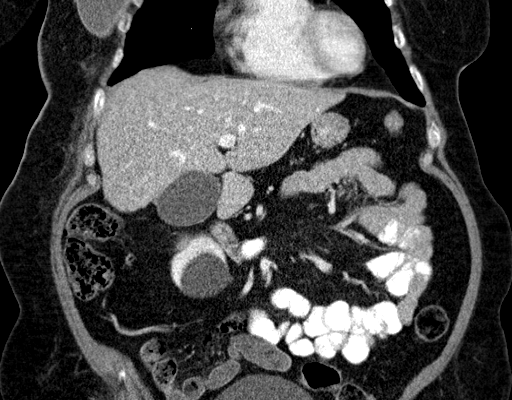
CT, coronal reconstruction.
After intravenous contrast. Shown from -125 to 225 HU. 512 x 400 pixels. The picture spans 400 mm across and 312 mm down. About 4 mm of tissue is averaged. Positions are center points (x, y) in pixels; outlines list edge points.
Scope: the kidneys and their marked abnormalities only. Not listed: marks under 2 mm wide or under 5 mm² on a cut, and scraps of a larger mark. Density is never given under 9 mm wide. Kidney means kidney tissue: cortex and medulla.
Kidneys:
Right kidney tissue: outline (194, 238) (209, 238) (221, 245) (223, 247) (223, 252) (227, 265) (212, 254) (204, 254) (197, 257) (187, 265) (182, 273) (181, 276) (181, 283) (183, 288) (182, 289) (174, 282) (172, 264) (175, 255) (179, 251) (179, 246) (184, 241). No left kidney on this image.
| Finding and side | Description | Size on this cut | Attenuation | Position |
|---|---|---|---|---|
| focal abnormality, right kidney | medial part | 39 by 32 mm | about 5 HU inside, near water density | outline (202, 254) (213, 254) (217, 256) (229, 269) (230, 279) (228, 284) (214, 294) (207, 296) (193, 296) (187, 294) (184, 291) (181, 285) (181, 275) (186, 265) (191, 260) |